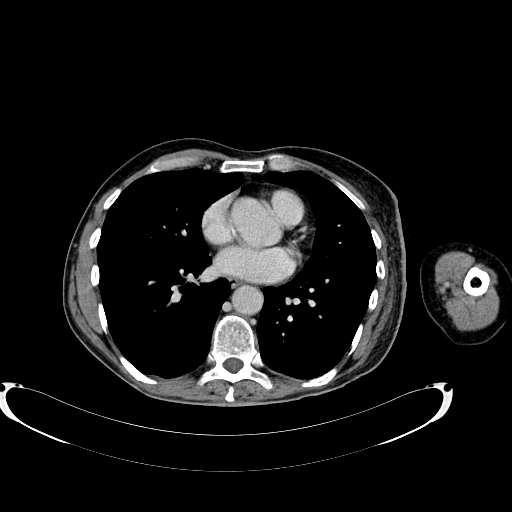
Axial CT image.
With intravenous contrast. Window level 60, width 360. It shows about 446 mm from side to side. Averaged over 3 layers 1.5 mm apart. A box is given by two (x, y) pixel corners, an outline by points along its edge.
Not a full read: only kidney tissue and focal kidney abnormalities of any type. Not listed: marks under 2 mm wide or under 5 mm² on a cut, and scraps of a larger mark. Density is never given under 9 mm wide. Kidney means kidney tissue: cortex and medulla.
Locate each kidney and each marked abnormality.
The slice lies above the level of the kidneys, by about 12 cm; no kidney tissue is cut.